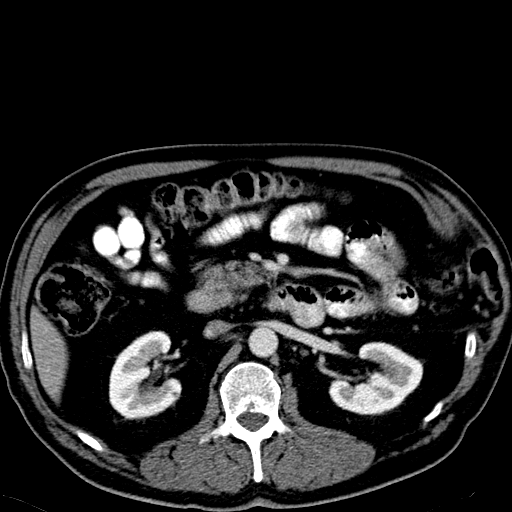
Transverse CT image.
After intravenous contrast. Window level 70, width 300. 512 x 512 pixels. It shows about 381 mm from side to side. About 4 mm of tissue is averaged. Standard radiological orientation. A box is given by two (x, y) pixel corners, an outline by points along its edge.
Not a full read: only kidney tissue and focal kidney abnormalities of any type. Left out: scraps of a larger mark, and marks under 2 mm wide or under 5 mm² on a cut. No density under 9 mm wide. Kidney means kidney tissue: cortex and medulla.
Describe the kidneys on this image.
The right renal parenchyma is at (107, 330)-(183, 420), cut through its mid portion. The left renal parenchyma is at (327, 341)-(425, 417), at the level of its mid portion.
Lesion of the right kidney, medial part, 6 x 4 mm, at (171, 391)-(181, 399).
No lesion is recorded in the left kidney on this cut.